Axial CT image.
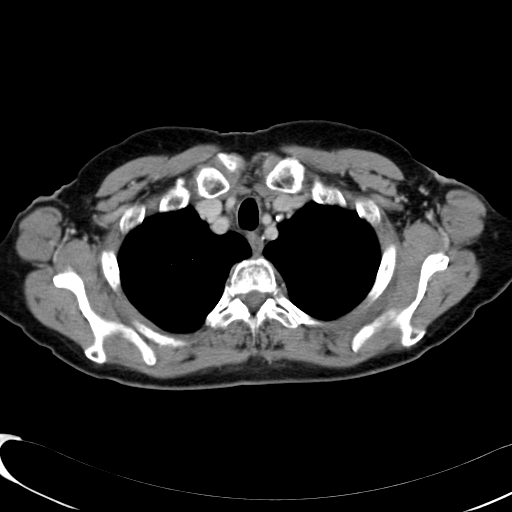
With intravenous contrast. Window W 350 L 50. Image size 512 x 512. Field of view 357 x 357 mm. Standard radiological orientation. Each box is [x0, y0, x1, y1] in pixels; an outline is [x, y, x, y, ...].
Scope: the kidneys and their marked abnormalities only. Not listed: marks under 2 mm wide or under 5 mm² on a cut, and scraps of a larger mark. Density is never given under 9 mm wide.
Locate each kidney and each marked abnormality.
This slice is about 23 cm above the level of the kidneys and shows no kidney.